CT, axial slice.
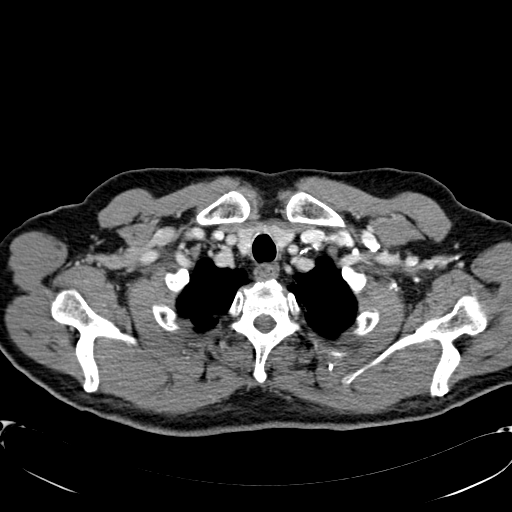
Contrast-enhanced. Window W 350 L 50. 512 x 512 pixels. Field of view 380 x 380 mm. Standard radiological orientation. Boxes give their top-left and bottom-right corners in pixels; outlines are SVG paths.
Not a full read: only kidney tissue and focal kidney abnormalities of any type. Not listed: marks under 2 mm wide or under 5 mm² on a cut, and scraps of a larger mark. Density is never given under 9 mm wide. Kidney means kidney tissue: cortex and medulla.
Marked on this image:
The slice lies above the level of the kidney, by roughly 25 cm; no kidney tissue is cut.